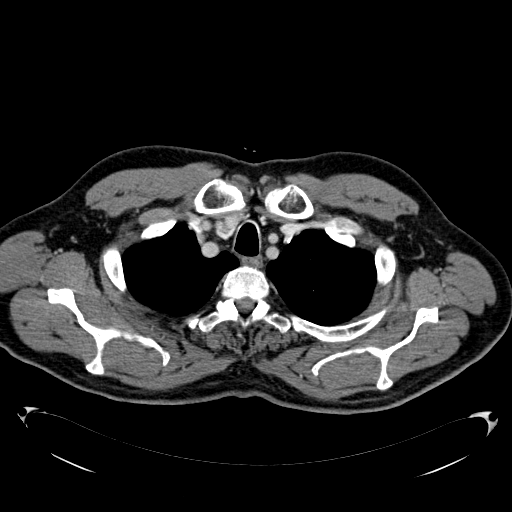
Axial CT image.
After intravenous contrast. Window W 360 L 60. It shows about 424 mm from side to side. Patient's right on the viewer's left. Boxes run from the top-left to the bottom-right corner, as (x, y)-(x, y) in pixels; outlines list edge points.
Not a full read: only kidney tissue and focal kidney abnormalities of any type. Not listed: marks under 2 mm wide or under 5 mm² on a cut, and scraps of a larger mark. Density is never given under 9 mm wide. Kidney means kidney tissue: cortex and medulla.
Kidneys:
The slice lies above the level of the kidney, by about 25 cm; no kidney tissue is cut.